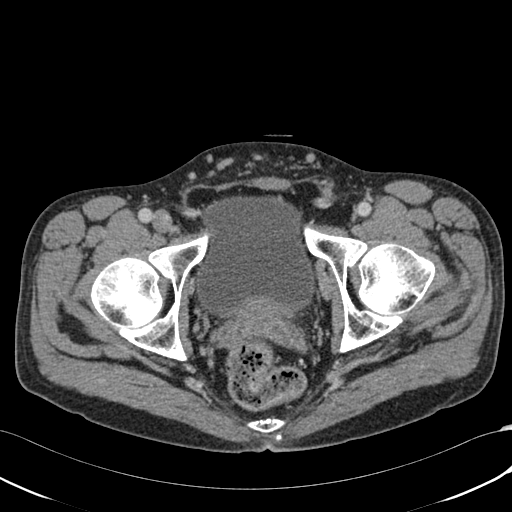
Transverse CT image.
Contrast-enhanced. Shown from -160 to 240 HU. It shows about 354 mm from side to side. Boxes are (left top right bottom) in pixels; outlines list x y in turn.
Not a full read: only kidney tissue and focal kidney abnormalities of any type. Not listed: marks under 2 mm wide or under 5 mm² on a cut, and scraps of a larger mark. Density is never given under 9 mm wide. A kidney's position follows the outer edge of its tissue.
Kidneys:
This slice is about 17 cm below the level of the kidneys and shows no kidney.